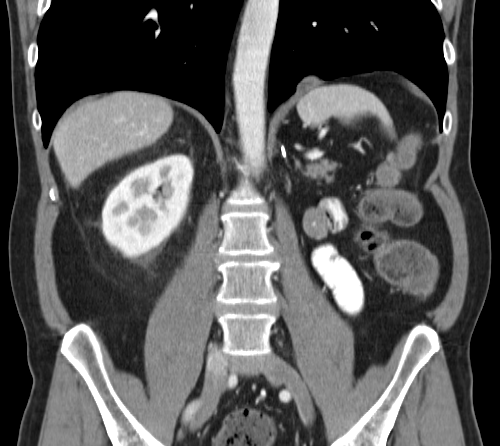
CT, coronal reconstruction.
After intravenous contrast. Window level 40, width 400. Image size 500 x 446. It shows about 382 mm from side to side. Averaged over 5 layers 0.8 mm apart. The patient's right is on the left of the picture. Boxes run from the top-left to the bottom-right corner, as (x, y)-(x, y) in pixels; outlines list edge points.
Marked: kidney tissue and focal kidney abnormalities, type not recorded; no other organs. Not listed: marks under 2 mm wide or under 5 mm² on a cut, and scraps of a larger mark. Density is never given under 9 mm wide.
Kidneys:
Right kidney (100, 152)-(195, 260). No left kidney on this image.